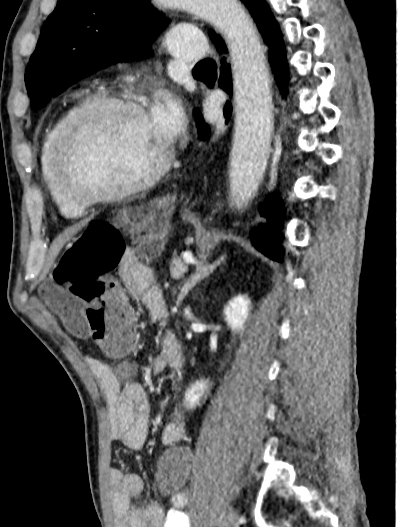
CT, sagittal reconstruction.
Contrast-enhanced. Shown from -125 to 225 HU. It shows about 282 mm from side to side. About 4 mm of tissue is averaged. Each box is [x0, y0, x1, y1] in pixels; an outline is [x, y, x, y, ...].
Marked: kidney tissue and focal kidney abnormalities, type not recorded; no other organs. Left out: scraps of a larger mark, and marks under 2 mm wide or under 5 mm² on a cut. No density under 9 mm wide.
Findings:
Left kidney tissue: in two parts, outline [197, 382, 205, 382, 206, 383, 206, 393, 197, 405, 193, 407, 187, 407, 185, 400, 186, 391, 192, 385] and outline [236, 296, 245, 296, 248, 299, 249, 301, 249, 312, 242, 327, 239, 330, 234, 331, 230, 327, 224, 311, 228, 302].
No lesion is recorded in the left kidney on this cut.